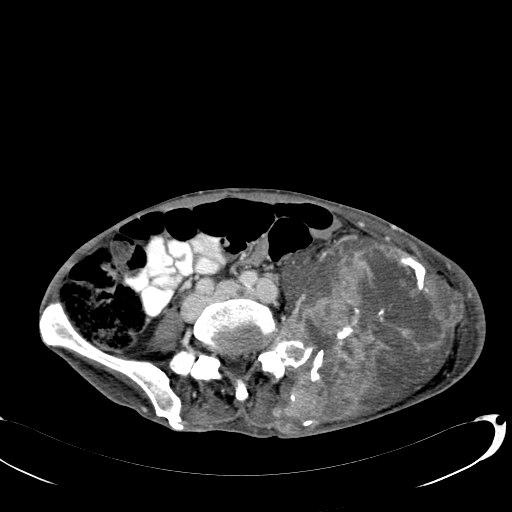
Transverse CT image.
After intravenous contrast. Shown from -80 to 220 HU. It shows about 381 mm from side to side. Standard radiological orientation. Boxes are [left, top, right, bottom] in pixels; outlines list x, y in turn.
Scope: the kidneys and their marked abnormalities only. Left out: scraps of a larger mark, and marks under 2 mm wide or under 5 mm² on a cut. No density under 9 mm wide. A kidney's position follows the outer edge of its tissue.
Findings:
This slice is less than 3 cm below the level of the kidney and shows no kidney.